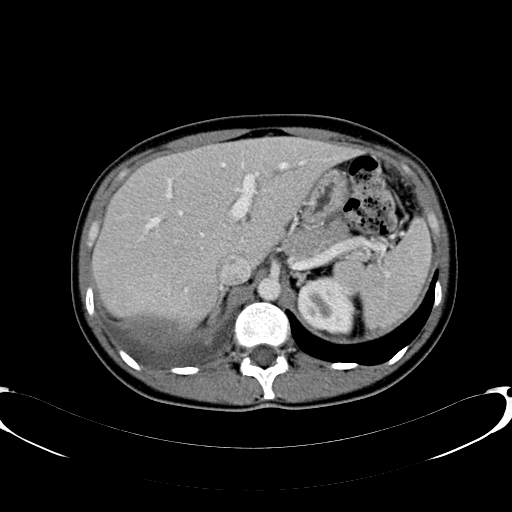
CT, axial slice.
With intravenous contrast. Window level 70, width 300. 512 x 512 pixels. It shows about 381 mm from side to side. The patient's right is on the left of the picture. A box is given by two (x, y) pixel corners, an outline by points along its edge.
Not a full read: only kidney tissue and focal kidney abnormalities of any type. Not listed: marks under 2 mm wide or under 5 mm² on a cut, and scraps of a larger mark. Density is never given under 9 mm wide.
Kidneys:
The right kidney is not seen on this cut. Left kidney tissue: outline (321, 278) (329, 278) (336, 281) (348, 295) (352, 302) (354, 307) (350, 326) (352, 330) (348, 336) (343, 333) (336, 333) (332, 335) (327, 330) (316, 328) (306, 320) (299, 308) (299, 294) (301, 290) (309, 283).
| Finding | Site and notes | Size | Density | Location |
|---|---|---|---|---|
| focal lesion, left kidney | only its edge is cut here | - | - | (335, 335)-(345, 341) |